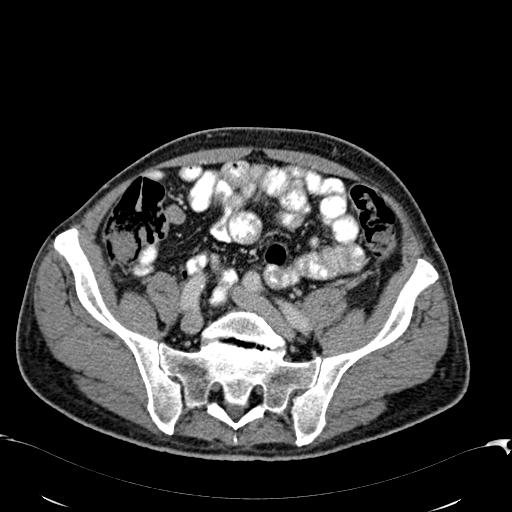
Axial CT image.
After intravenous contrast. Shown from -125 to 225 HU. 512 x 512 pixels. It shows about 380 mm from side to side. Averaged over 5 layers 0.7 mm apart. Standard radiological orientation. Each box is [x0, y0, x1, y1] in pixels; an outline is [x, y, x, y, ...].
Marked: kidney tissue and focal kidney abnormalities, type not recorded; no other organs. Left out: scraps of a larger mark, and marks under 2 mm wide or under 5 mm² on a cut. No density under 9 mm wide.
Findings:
No kidney is on this slice, which lies less than 3 cm below the level of the kidneys.